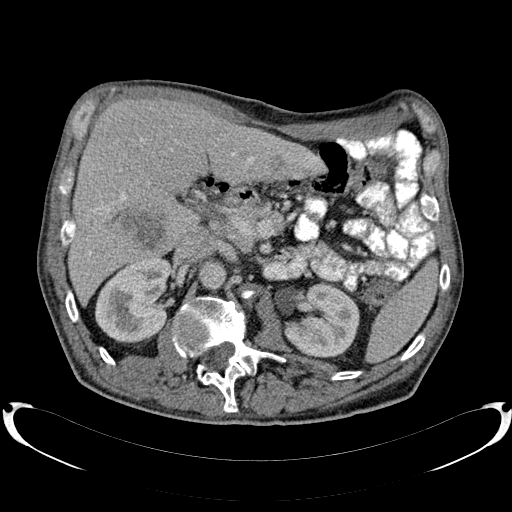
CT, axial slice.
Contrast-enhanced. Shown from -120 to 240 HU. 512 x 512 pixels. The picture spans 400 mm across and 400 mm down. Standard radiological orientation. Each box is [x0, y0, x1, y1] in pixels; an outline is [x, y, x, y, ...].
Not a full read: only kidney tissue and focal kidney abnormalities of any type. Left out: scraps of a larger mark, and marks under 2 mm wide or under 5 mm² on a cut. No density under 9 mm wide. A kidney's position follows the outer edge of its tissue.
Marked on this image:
Right kidney [93, 255, 172, 344]; the slice crosses its middle third. Left kidney [283, 282, 362, 359], cut through its middle third.
No focal abnormality is marked in either kidney on this image.